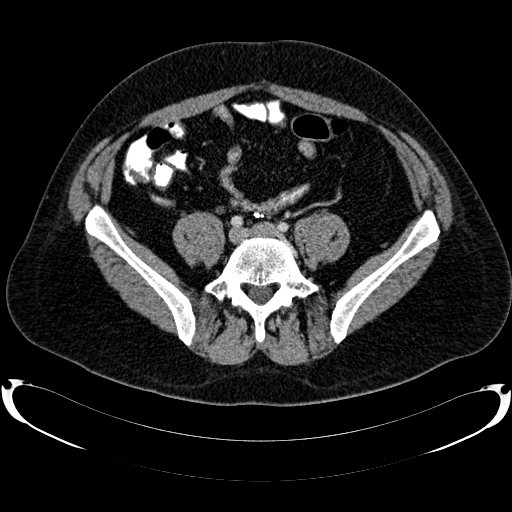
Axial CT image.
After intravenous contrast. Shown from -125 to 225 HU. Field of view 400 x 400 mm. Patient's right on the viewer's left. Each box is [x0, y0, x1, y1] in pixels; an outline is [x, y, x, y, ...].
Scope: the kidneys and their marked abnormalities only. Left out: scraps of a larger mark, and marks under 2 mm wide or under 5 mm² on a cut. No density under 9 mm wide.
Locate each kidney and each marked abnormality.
The slice lies below the level of the kidneys, by roughly 6 cm; no kidney tissue is cut.